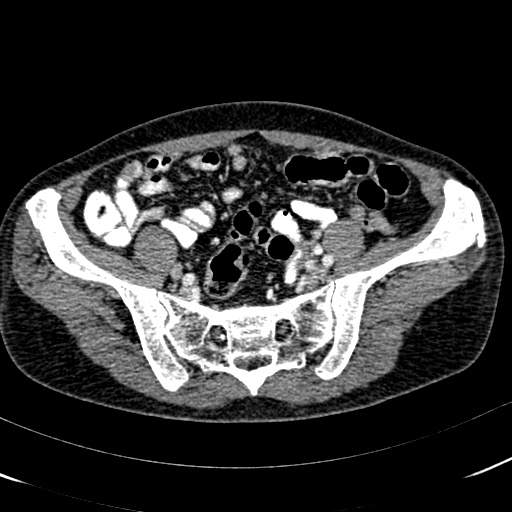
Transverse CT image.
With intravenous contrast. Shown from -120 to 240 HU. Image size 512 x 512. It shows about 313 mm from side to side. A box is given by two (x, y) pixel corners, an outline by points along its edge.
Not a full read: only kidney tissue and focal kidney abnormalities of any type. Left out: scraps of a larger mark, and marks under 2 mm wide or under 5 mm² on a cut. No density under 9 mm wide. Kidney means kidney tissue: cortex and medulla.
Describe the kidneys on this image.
The slice lies below the level of the kidneys, by roughly 9 cm; no kidney tissue is cut.